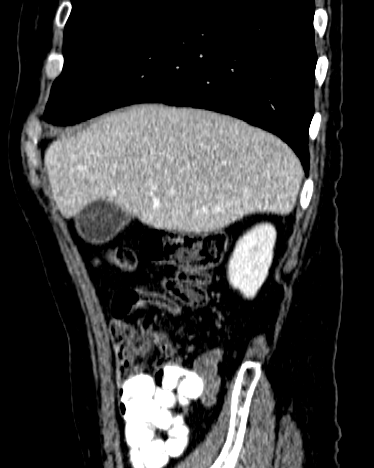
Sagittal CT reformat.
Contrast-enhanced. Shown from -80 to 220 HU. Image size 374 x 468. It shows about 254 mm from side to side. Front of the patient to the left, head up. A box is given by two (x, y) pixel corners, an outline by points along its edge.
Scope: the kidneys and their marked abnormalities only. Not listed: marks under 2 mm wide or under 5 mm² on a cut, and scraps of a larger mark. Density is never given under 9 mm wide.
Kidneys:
Right kidney tissue: outline (259, 221) (272, 223) (275, 227) (276, 241) (273, 250) (272, 260) (268, 268) (266, 278) (260, 286) (256, 295) (247, 299) (237, 291) (228, 280) (229, 261) (235, 243) (245, 234) (249, 227) (252, 227).
No focal lesion is recorded in the right kidney on this cut.